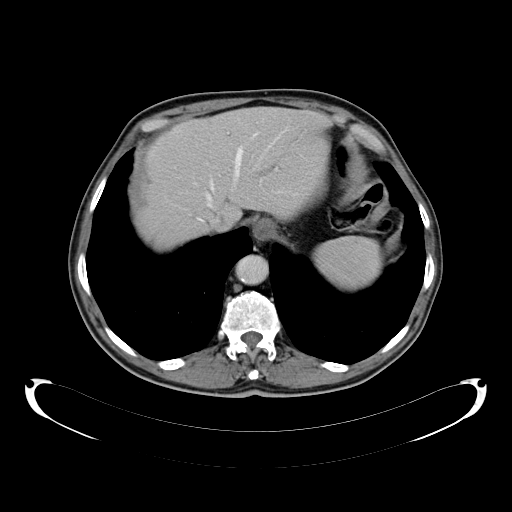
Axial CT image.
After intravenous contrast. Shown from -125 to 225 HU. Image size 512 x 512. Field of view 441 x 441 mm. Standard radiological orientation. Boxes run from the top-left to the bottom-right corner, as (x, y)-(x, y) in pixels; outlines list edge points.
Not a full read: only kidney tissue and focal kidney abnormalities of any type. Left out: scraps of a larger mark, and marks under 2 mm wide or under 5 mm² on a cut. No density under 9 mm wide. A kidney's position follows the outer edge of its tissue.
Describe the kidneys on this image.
The slice lies above the level of the kidneys, by less than 3 cm; no kidney tissue is cut.